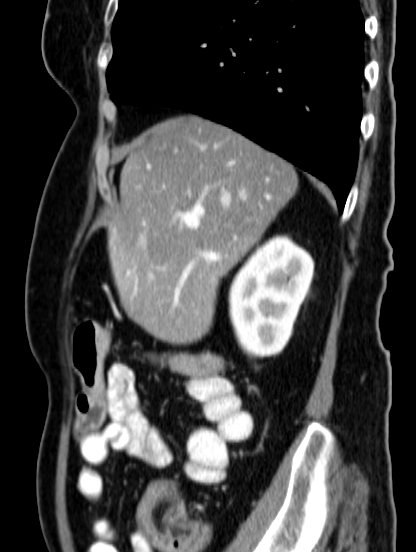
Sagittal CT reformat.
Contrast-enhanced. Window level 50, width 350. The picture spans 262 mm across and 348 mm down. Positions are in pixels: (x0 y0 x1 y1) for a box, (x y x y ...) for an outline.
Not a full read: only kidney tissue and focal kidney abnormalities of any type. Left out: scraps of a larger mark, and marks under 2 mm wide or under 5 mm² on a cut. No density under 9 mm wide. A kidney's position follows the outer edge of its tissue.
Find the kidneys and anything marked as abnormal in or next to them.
The right renal parenchyma is at (228 236 316 357).
The right kidney shows no marked lesion here.